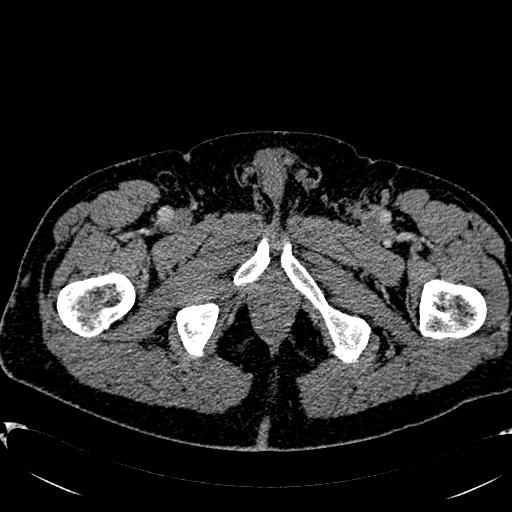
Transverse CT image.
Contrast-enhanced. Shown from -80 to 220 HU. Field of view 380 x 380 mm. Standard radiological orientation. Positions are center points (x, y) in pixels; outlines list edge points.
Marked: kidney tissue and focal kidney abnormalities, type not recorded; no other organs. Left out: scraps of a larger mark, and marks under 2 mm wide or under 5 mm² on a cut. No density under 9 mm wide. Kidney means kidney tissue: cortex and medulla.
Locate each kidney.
The slice lies below the level of the kidney, by about 23 cm; no kidney tissue is cut.
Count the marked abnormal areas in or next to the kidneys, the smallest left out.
None.